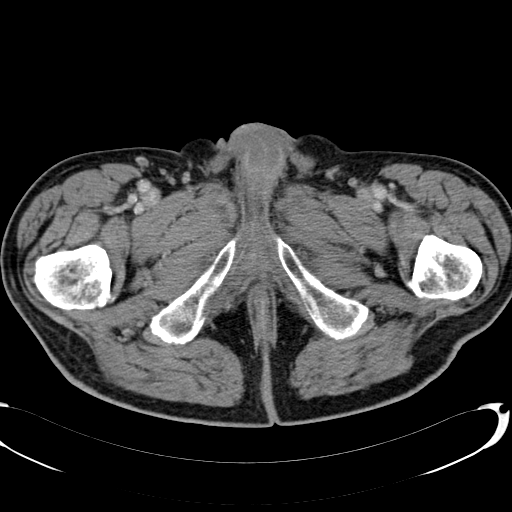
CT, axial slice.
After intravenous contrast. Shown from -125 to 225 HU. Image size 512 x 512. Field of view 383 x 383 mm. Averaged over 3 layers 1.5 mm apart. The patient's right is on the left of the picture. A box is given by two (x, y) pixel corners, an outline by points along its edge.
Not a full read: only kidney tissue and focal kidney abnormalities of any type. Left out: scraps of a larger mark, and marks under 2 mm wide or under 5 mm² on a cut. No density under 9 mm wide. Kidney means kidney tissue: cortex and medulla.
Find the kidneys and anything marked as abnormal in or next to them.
This slice is roughly 16 cm below the level of the kidneys and shows no kidney.